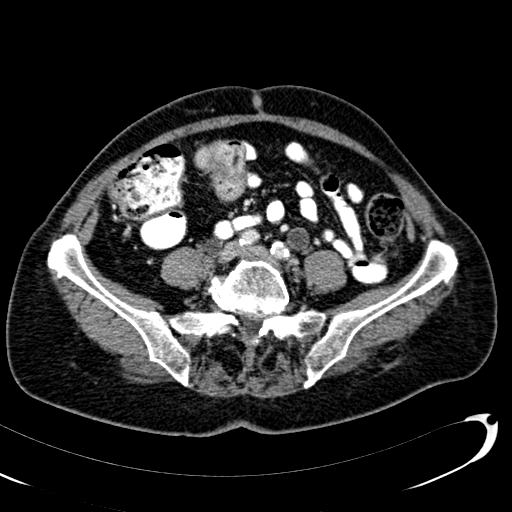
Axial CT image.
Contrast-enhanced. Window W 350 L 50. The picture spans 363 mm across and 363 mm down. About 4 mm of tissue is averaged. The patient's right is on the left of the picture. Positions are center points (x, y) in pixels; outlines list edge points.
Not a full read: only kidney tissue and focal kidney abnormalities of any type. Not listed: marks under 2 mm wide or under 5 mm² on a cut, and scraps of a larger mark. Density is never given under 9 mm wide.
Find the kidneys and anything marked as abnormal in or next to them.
No kidney is on this slice, which lies less than 3 cm below the level of the kidneys.